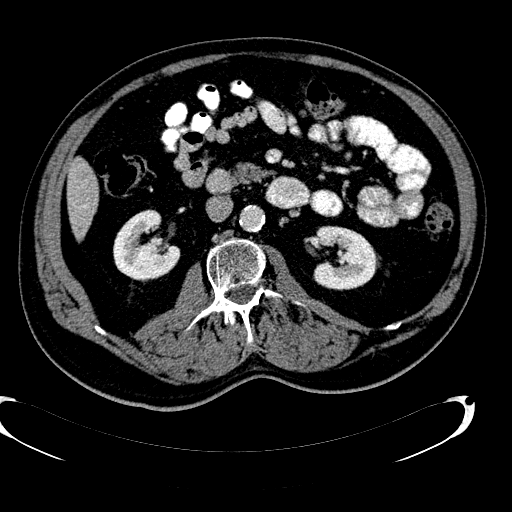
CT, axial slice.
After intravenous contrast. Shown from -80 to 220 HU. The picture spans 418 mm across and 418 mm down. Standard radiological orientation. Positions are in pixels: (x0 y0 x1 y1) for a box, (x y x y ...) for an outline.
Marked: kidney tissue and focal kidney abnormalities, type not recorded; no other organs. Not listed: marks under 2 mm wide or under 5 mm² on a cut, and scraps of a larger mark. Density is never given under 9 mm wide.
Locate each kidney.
The right renal parenchyma is at (111 208 182 282); the slice crosses its interpolar region. The left renal parenchyma is at (312 225 378 291), at the level of its interpolar region.
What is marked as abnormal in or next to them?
No focal abnormality is recorded in either kidney on this cut.